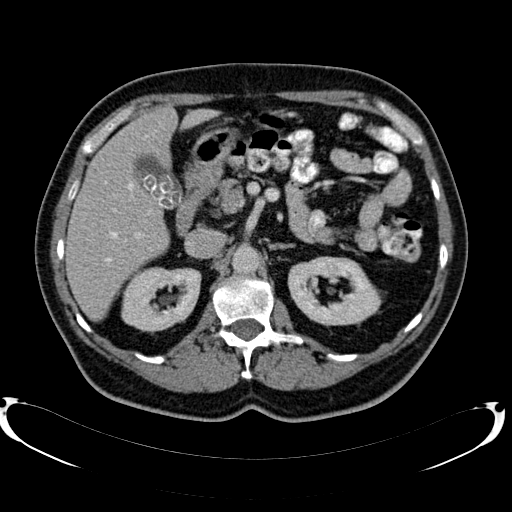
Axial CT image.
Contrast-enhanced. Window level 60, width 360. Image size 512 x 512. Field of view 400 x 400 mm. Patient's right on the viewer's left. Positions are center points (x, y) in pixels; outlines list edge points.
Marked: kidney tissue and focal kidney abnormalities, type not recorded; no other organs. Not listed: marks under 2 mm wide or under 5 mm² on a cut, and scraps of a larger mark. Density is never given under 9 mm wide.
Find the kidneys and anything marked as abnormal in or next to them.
Right kidney tissue: outline (150, 268) (162, 268) (168, 271) (189, 268) (197, 271) (201, 276) (200, 291) (197, 302) (189, 315) (184, 320) (179, 321) (160, 331) (154, 332) (148, 332) (135, 328) (125, 323) (122, 319) (122, 306) (127, 286) (132, 279) (139, 273). Left kidney tissue: outline (321, 257) (334, 257) (353, 260) (352, 261) (363, 270) (376, 291) (378, 296) (378, 305) (376, 309) (370, 316) (363, 319) (360, 323) (345, 326) (325, 325) (317, 323) (306, 315) (294, 302) (288, 287) (288, 278) (292, 268) (301, 263) (315, 260); the slice crosses its mid portion.
No abnormality is recorded in either kidney on this cut.